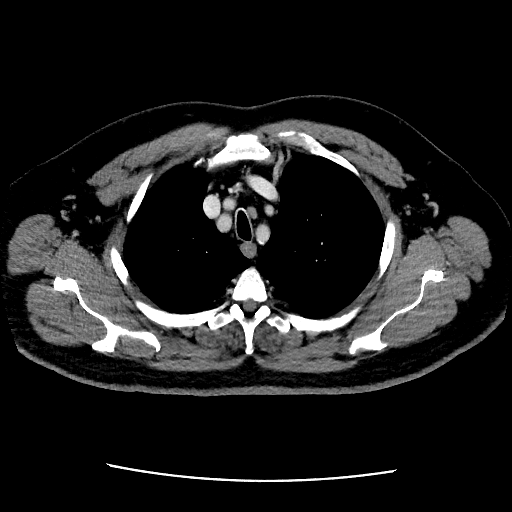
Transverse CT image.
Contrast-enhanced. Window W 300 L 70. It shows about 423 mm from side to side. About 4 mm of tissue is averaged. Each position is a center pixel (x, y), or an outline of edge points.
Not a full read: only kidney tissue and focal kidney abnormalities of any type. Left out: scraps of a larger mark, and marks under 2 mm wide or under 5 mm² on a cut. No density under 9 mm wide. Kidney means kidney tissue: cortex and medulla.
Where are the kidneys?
The slice lies above the level of the kidneys, by about 23 cm; no kidney tissue is cut.
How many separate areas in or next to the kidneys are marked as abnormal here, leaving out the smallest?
None.